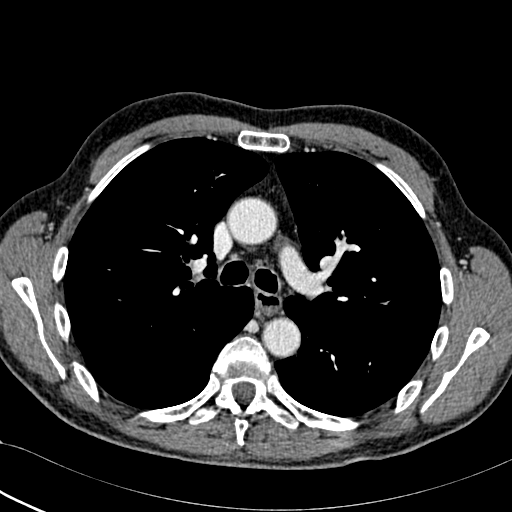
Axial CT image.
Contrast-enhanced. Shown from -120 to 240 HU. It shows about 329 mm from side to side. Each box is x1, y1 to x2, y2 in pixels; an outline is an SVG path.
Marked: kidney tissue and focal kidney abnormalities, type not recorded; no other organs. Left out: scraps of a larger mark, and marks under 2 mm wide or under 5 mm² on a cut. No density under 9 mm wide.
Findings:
The slice lies above the level of the kidney, by about 17 cm; no kidney tissue is cut.